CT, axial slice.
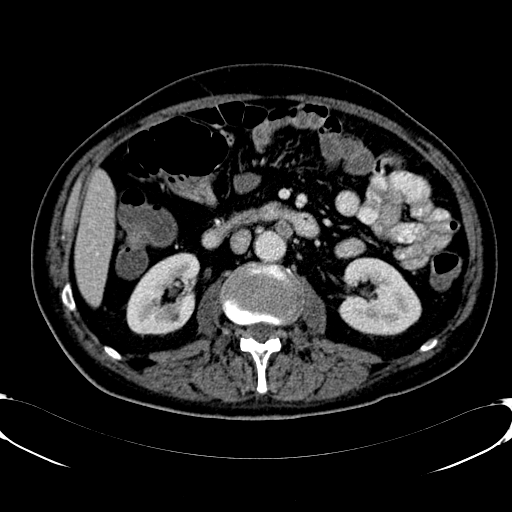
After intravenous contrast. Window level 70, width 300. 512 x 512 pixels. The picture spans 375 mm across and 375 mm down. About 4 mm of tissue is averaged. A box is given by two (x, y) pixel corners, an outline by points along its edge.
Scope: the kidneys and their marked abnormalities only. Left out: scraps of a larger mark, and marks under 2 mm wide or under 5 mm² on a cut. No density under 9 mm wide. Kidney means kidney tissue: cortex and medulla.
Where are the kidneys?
Right kidney tissue: (125, 251)-(202, 337), cut through its mid portion. Left kidney (337, 256)-(424, 336).
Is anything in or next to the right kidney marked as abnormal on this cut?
Yes. Focal lesion of the right kidney, at (169, 311)-(181, 323); only its edge is cut here.
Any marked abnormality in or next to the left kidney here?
No. The left kidney shows no marked focal lesion here.